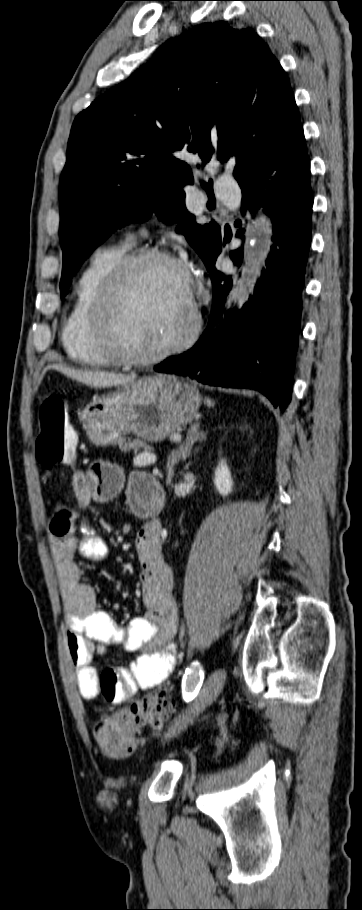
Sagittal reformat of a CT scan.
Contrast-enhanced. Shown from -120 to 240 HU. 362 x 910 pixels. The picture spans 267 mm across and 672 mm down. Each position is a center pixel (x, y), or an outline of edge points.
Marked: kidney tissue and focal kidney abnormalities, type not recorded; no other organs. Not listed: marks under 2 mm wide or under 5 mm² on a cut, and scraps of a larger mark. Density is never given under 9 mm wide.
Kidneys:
Left kidney tissue: outline (223, 457) (228, 460) (230, 474) (233, 478) (233, 492) (227, 496) (223, 496) (217, 492) (215, 489) (213, 480) (214, 479) (215, 468).
No focal abnormality is marked in the left kidney on this image.